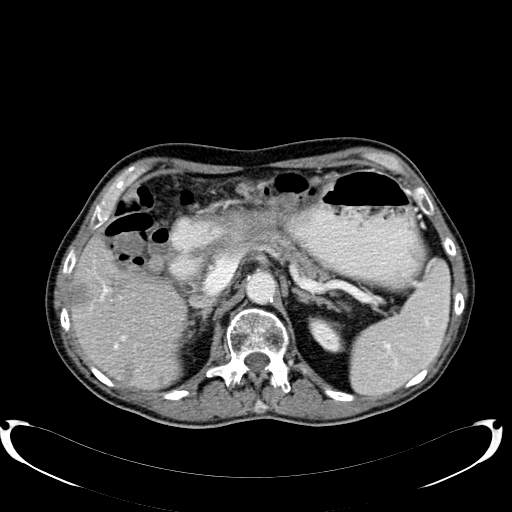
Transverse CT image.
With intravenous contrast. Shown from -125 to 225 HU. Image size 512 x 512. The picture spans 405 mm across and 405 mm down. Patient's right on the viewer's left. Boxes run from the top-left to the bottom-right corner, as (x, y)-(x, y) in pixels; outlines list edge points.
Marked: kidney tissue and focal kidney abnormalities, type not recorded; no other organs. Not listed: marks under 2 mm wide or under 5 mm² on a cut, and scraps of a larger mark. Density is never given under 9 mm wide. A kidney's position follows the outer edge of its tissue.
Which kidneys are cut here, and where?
No right kidney on this image. The left renal parenchyma is at (308, 318)-(345, 353), at the level of its upper pole.
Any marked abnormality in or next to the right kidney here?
No.
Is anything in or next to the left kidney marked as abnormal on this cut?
No. No lesion is recorded in the left kidney on this cut.